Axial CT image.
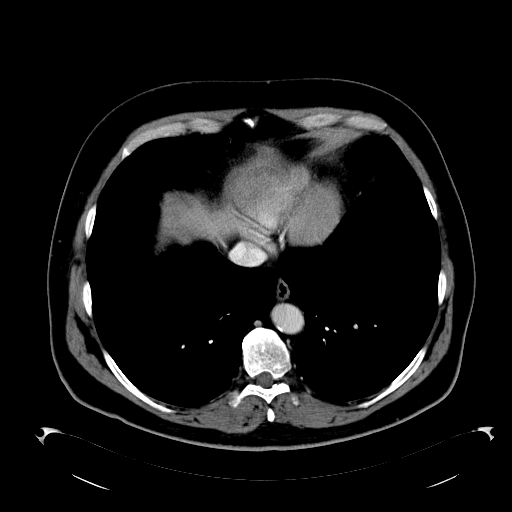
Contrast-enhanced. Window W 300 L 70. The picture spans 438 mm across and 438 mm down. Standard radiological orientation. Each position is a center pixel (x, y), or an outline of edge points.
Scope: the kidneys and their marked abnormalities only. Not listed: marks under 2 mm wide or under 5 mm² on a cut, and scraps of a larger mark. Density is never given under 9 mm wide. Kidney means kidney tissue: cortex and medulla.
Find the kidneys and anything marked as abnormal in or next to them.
This slice is about 8 cm above the level of the kidneys and shows no kidney.